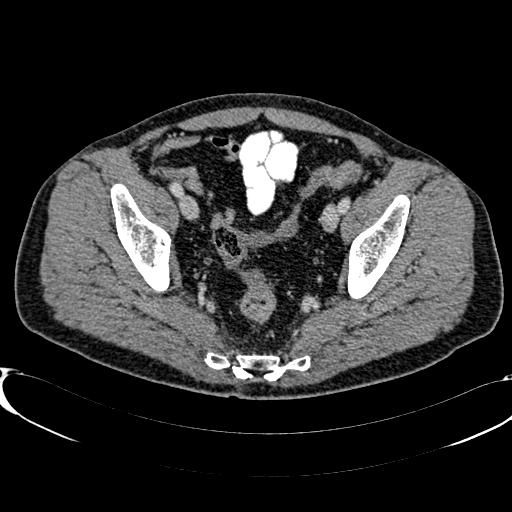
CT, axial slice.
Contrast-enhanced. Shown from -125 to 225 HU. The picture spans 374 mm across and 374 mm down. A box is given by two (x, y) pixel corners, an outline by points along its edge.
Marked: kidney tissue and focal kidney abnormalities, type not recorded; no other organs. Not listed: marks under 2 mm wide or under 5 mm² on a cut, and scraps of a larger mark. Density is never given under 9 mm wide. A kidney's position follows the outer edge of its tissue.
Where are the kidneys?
No kidney is on this slice, which lies roughly 15 cm below the level of the kidneys.
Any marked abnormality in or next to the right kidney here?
No.
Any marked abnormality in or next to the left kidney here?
No.